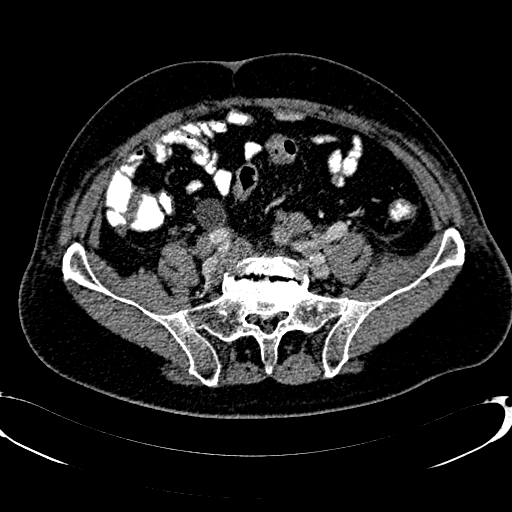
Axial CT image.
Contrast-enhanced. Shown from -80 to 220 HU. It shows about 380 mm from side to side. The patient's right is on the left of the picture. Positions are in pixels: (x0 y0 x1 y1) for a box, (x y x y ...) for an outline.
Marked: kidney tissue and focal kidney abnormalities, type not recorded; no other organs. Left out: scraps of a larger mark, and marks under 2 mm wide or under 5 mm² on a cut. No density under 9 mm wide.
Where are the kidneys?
This slice is roughly 6 cm below the level of the kidneys and shows no kidney.
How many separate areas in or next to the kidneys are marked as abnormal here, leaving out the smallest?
None.